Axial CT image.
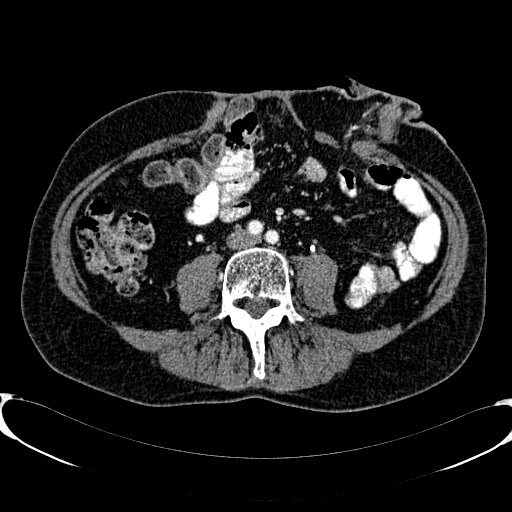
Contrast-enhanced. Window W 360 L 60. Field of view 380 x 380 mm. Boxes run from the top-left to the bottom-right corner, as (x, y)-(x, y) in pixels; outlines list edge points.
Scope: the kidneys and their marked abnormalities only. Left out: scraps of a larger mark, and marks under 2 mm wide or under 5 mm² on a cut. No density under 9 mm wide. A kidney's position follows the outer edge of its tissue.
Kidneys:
This slice is about 3 cm below the level of the kidneys and shows no kidney.